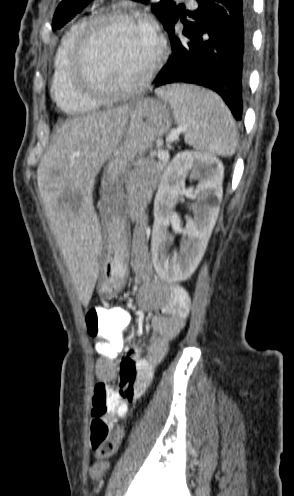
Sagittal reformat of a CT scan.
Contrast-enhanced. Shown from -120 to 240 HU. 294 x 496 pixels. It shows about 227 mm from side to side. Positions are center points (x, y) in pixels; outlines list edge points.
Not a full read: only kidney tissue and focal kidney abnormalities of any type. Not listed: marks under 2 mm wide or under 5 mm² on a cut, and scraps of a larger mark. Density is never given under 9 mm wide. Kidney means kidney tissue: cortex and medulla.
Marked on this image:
Left kidney tissue: outline (183, 152) (201, 152) (203, 154) (207, 154) (214, 157) (223, 164) (221, 188) (222, 200) (219, 201) (213, 193) (211, 193) (206, 198) (205, 201) (208, 206) (211, 208) (214, 206) (220, 206) (220, 210) (216, 217) (212, 233) (208, 240) (205, 251) (198, 266) (193, 271) (193, 274) (183, 282) (174, 282) (169, 284) (161, 280) (152, 259) (151, 237) (154, 217) (153, 208) (158, 183) (162, 175) (164, 174) (171, 161).
[{"finding": "focal abnormality", "kidney": "left", "site": "posterior middle third", "size": "12 x 11 mm", "density": "average density 10 HU, close to water in density", "location": "center (212, 200)"}]